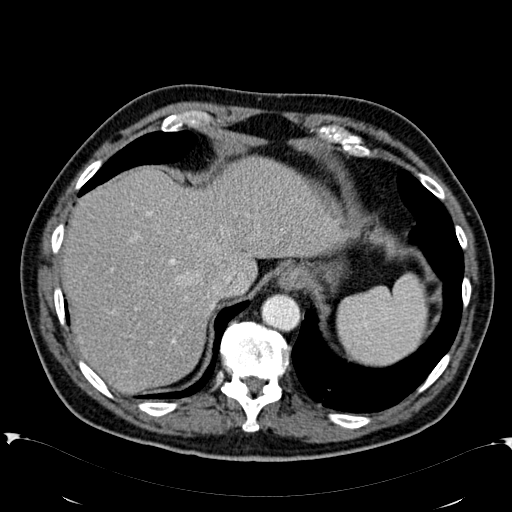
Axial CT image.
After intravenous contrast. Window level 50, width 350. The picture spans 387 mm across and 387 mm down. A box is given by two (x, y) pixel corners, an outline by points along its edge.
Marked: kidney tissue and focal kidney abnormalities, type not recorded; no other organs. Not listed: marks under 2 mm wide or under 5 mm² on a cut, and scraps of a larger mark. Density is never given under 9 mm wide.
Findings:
The slice lies above the level of the kidneys, by less than 3 cm; no kidney tissue is cut.